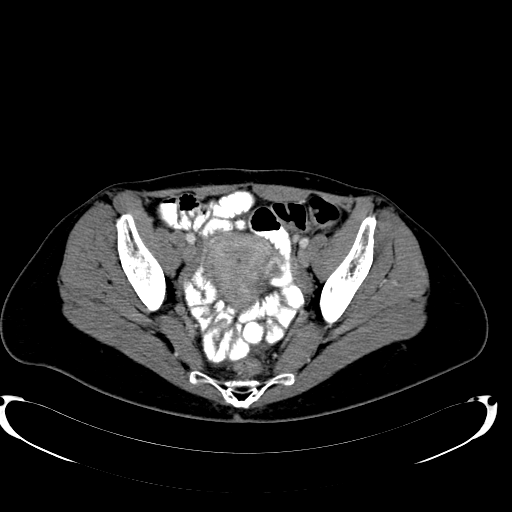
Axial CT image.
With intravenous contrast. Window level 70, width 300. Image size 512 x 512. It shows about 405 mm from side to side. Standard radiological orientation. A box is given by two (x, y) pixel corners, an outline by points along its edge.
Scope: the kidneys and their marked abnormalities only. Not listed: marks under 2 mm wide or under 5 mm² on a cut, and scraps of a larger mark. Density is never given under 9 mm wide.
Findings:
This slice is roughly 12 cm below the level of the kidney and shows no kidney.